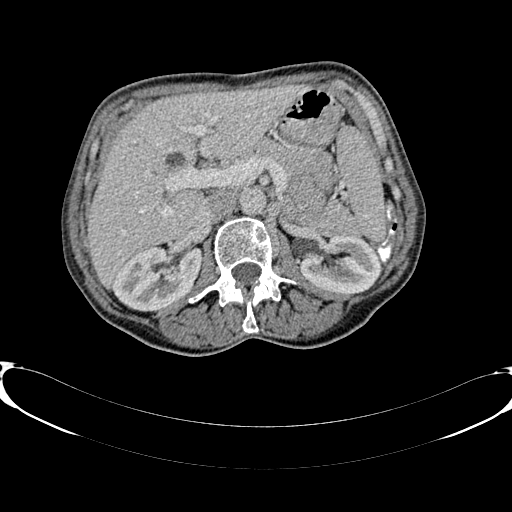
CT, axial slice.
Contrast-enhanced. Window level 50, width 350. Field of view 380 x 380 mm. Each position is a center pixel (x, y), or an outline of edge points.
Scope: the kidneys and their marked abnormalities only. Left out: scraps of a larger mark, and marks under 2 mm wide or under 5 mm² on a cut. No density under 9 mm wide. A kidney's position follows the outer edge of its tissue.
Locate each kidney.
Right kidney tissue: outline (153, 248) (164, 249) (167, 251) (168, 254) (168, 252) (170, 253) (171, 261) (169, 270) (172, 274) (178, 273) (181, 260) (186, 252) (189, 250) (199, 250) (200, 252) (201, 251) (200, 271) (198, 272) (190, 291) (181, 301) (155, 311) (139, 311) (124, 306) (117, 298) (115, 291) (115, 281) (119, 273) (122, 268) (135, 256) (149, 251) (146, 249), cut through its mid portion. Left kidney tissue: outline (336, 236) (355, 236) (356, 238) (364, 240) (376, 251) (379, 261) (381, 263) (381, 273) (379, 279) (369, 290) (361, 294) (354, 295) (334, 294) (313, 286) (309, 282) (307, 282) (302, 275) (300, 271) (300, 263) (304, 258) (322, 259) (323, 263) (329, 267) (346, 254) (345, 253) (333, 253) (329, 249) (329, 241) (332, 239) (330, 237); the slice crosses its mid portion.
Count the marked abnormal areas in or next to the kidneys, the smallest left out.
One.
- Lesion of the right kidney, at center (146, 294); only its edge is cut here.
No focal abnormality is marked in the left kidney on this image.